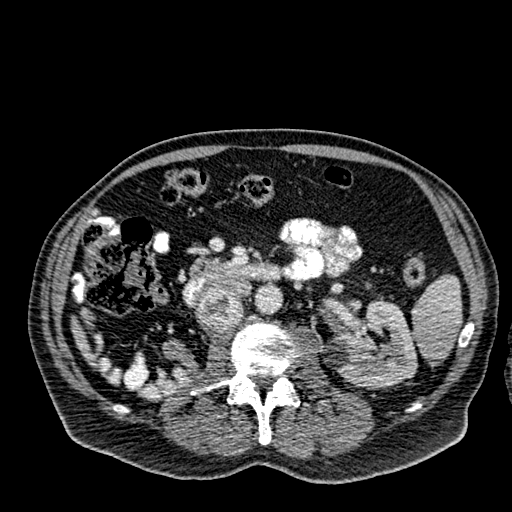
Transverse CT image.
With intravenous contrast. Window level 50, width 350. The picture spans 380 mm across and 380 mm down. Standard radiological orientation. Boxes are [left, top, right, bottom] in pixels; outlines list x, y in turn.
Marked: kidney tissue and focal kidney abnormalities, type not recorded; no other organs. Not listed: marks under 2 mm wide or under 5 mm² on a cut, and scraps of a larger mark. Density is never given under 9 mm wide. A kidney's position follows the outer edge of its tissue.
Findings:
Right kidney tissue: outline [216, 288, 228, 288, 235, 291, 241, 299, 242, 303, 242, 315, 240, 320, 232, 329, 226, 332, 207, 331, 200, 325, 197, 315, 197, 304, 201, 298, 209, 291]; the outlined structure lies near the midline and may not be kidney. Left kidney tissue: outline [374, 302, 391, 303, 399, 309, 408, 323, 416, 351, 417, 369, 414, 376, 410, 380, 393, 388, 367, 388, 357, 386, 334, 370, 345, 365, 349, 358, 349, 349, 342, 340, 338, 339, 339, 337, 346, 337, 354, 341, 357, 341, 370, 349, 378, 356, 383, 358, 388, 358, 390, 356, 392, 358, 393, 357, 393, 334, 393, 333, 392, 336, 389, 331, 385, 328, 375, 328, 370, 326, 367, 319, 368, 310, 371, 304], cut through its mid portion.
- 23 by 22 mm lesion of the left kidney, medial part, outline [329, 339, 343, 340, 349, 348, 349, 359, 347, 364, 343, 367, 336, 369, 329, 369, 327, 368, 321, 357, 322, 345]; mean about -10 HU, lower than the kidney tissue beside it (about 90 HU).
The right kidney shows no marked lesion here.